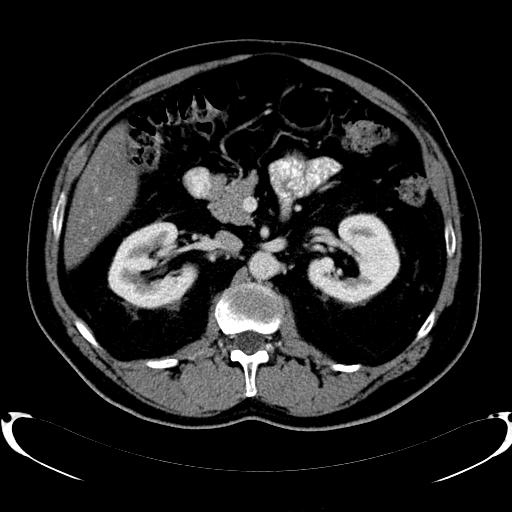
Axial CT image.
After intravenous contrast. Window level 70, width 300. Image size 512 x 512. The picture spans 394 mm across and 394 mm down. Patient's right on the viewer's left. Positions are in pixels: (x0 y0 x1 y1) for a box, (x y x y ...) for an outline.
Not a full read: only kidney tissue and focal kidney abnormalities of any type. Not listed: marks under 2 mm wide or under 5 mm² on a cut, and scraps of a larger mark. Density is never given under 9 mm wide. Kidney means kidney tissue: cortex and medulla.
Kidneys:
The right renal parenchyma is at (106 220 200 311); the slice crosses its middle third. Left kidney tissue: (306 213 401 304), at the level of its middle third.
No focal lesion is recorded in either kidney on this cut.